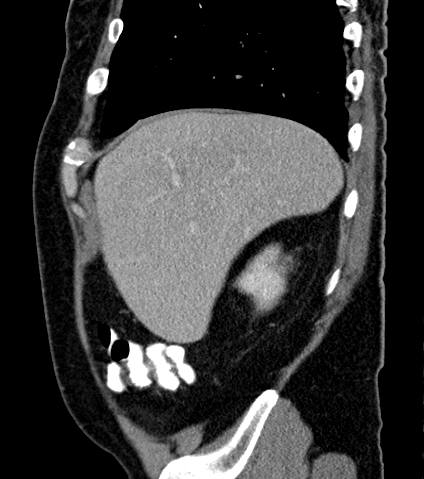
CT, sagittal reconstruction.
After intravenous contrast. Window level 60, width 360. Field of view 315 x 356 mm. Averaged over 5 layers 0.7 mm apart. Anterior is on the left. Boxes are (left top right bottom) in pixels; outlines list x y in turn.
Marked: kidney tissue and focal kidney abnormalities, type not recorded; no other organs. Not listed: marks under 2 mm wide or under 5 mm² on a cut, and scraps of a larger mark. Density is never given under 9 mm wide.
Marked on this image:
Right kidney tissue: (234 243 289 312).
The right kidney shows no marked focal abnormality here.